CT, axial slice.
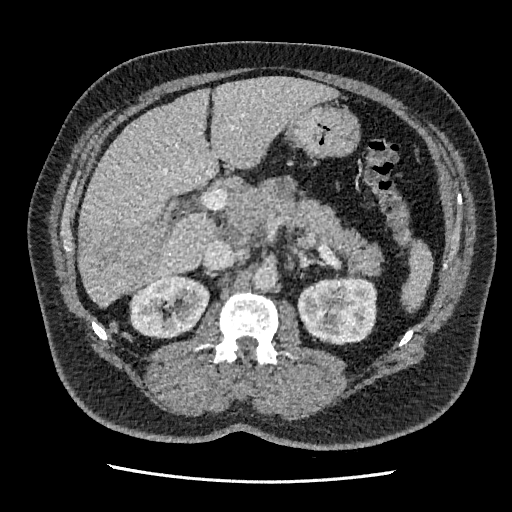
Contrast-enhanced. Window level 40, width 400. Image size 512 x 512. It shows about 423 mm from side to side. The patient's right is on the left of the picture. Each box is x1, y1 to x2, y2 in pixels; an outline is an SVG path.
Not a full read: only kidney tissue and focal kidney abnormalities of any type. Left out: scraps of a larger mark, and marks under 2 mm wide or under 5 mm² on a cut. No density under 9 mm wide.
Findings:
Right kidney x1=128 y1=275 x2=211 y2=340, at the level of its upper third. Left kidney x1=296 y1=277 x2=379 y2=347; the slice crosses its upper third.
No focal abnormality is marked in either kidney on this image.